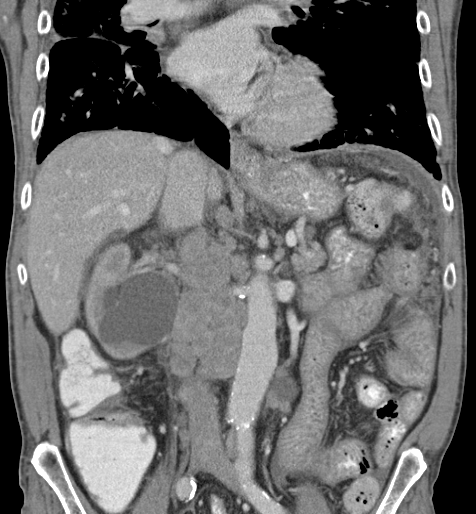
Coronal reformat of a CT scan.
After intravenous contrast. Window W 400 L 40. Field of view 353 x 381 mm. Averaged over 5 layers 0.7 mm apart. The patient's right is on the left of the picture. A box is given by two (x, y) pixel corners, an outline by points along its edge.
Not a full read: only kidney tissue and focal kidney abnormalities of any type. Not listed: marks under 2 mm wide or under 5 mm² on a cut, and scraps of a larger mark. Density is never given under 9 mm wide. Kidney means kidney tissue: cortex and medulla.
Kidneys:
Right kidney tissue: outline (115, 244) (125, 244) (129, 247) (129, 265) (123, 280) (107, 295) (106, 316) (102, 327) (102, 331) (107, 335) (107, 341) (109, 339) (112, 340) (118, 334) (121, 334) (127, 341) (129, 341) (133, 345) (141, 345) (148, 347) (132, 359) (113, 358) (104, 349) (102, 344) (94, 335) (88, 326) (86, 319) (85, 300) (87, 287) (91, 279) (91, 276) (102, 253) (107, 248). The left kidney is not seen on this cut.
No focal abnormality is marked in the right kidney on this image.